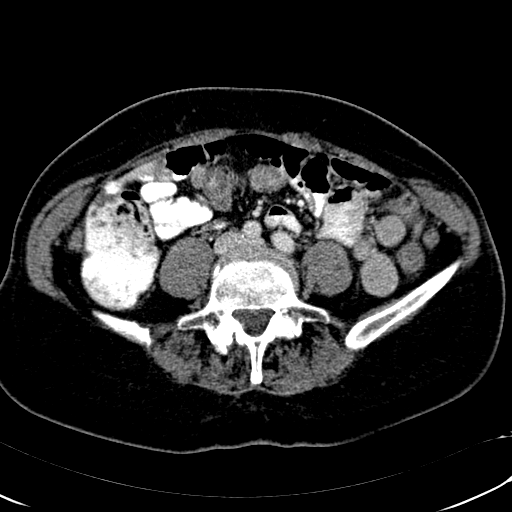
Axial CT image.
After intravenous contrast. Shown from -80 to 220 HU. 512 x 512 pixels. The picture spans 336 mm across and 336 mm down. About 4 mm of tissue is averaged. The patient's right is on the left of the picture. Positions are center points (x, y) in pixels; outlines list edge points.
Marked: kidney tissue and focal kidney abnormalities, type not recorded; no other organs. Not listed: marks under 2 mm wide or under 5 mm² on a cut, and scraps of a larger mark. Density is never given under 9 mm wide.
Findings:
No kidney is on this slice, which lies roughly 3 cm below the level of the kidneys.